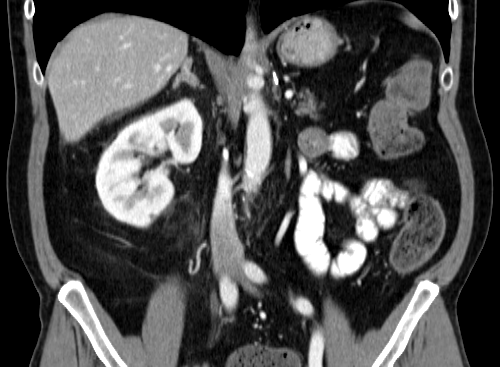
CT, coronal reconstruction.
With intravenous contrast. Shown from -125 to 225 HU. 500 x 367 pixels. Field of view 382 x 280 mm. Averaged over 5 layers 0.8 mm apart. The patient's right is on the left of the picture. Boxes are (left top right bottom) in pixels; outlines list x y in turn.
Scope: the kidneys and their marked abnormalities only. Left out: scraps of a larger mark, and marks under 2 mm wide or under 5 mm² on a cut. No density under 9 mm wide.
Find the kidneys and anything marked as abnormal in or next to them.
Right kidney tissue: outline (184 100 193 104 202 118 203 122 202 148 198 157 195 161 190 164 175 163 173 161 172 152 167 144 156 144 153 150 136 151 134 152 138 154 141 160 140 169 137 174 139 178 137 188 142 189 147 184 147 177 150 173 156 171 166 171 167 176 173 185 174 193 170 203 159 216 150 216 150 217 153 219 148 227 141 228 118 220 114 216 112 216 102 203 98 190 96 188 96 175 99 162 101 160 103 153 118 136 119 133 131 123 140 118 153 114 159 110 172 106). There is no left kidney.
Right renal focal lesion, at (149 214 156 219); smaller than 5 mm in this plane.